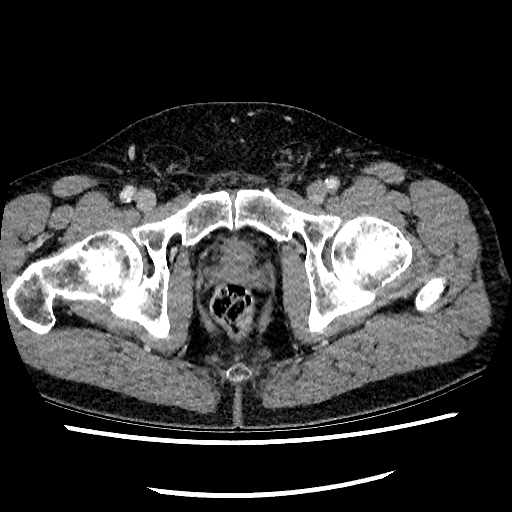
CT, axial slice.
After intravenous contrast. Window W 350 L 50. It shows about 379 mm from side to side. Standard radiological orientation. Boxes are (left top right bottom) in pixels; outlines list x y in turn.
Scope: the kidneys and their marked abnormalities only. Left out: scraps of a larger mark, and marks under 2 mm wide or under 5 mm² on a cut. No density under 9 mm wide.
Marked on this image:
No kidney is on this slice, which lies roughly 20 cm below the level of the kidneys.